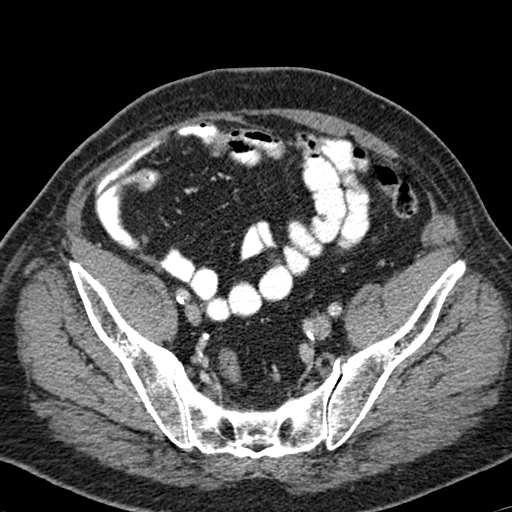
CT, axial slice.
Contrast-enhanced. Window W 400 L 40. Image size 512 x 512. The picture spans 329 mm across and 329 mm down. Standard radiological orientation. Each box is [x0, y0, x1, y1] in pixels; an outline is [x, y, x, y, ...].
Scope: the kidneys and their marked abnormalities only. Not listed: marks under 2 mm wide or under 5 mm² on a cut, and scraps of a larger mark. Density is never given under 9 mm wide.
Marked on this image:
The slice lies below the level of the kidneys, by roughly 9 cm; no kidney tissue is cut.